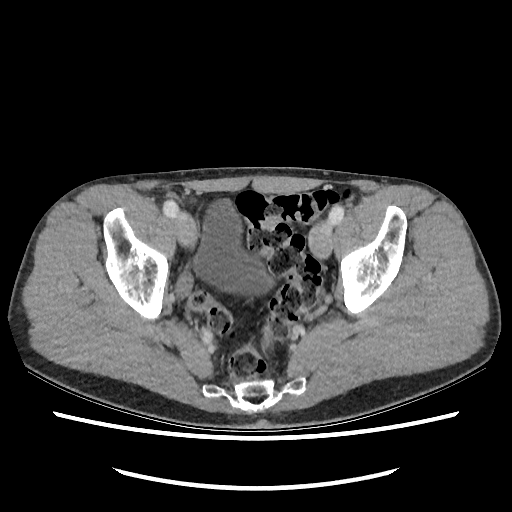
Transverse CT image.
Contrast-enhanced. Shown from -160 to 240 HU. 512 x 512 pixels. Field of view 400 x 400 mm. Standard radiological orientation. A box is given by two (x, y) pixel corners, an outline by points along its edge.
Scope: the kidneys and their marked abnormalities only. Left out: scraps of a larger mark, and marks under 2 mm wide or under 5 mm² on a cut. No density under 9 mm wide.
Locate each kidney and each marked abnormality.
This slice is about 15 cm below the level of the kidneys and shows no kidney.